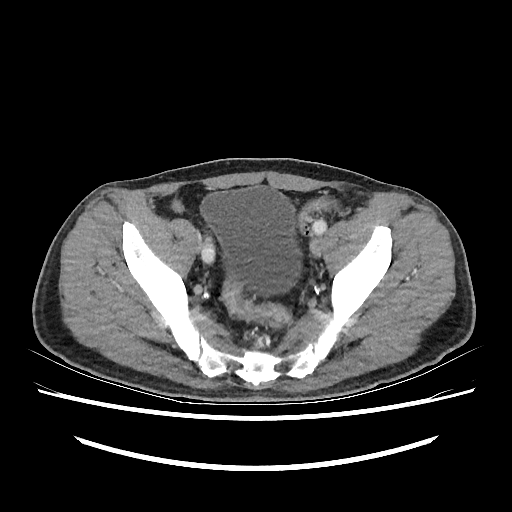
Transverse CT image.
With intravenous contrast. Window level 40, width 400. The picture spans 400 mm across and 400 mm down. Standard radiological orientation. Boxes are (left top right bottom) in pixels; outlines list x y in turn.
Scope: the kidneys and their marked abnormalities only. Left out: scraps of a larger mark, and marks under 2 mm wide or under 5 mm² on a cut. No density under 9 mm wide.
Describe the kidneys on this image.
This slice is roughly 12 cm below the level of the kidneys and shows no kidney.